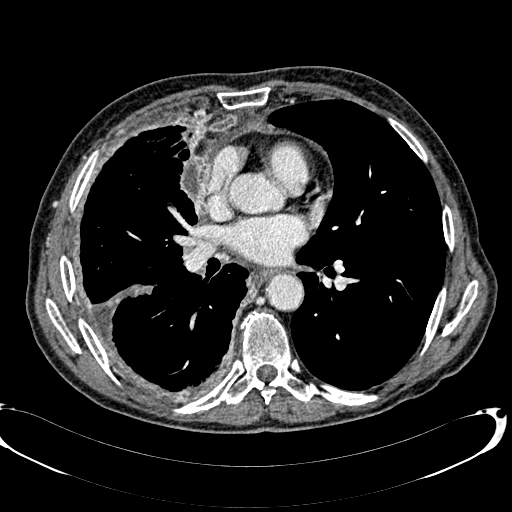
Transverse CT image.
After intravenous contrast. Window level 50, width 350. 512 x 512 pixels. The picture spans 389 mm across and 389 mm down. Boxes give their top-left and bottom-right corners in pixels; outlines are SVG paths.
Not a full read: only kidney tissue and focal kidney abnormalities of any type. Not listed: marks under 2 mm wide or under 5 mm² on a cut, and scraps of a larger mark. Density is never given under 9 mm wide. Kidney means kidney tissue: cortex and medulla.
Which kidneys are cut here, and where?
This slice is roughly 12 cm above the level of the kidney and shows no kidney.
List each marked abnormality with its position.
None.